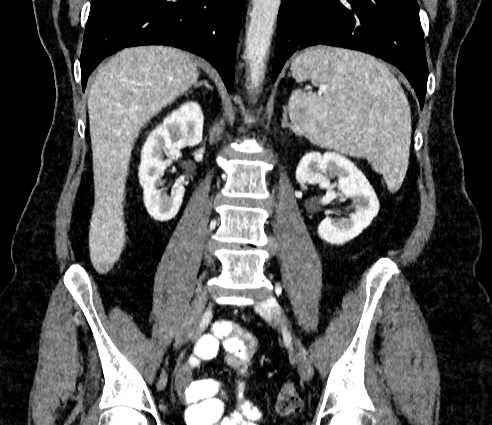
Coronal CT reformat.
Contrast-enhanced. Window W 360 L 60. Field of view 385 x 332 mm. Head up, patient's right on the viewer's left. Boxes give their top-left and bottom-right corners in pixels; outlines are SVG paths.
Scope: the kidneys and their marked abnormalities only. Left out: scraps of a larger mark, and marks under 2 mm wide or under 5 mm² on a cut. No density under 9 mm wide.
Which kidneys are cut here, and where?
Right kidney tissue: outline M187 102H193L197 104L204 115L202 140L196 145H188L175 149L174 158L164 159L168 162V165L163 175V183L159 187L165 189L167 194H170L175 182H179L184 192V198L179 212L172 220L164 222L156 221L146 207L145 194L139 177V168L142 163V151L151 134L161 124L163 120L169 115L178 112L181 109V106Z. Left kidney tissue: outline M313 152H334L347 157L364 175L372 186L378 198L380 207L377 215L358 235L345 243H334L324 238L320 234L318 229L320 222L328 217L338 219L349 218L353 212L352 202L342 196L337 195V191L335 189H327L322 187L319 183L308 184L306 187H303L296 179V171L300 161L306 155Z.
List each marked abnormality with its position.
No focal abnormality is marked in either kidney on this image.